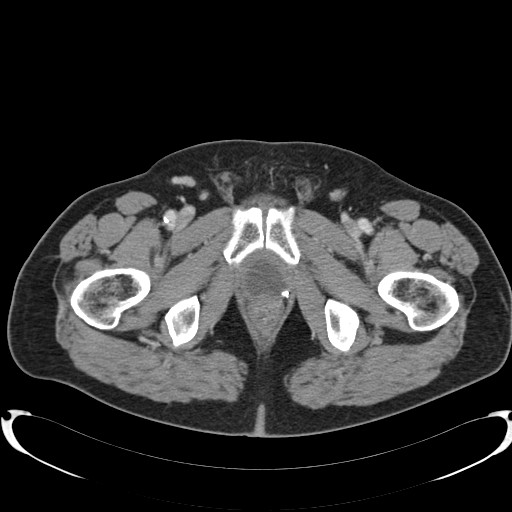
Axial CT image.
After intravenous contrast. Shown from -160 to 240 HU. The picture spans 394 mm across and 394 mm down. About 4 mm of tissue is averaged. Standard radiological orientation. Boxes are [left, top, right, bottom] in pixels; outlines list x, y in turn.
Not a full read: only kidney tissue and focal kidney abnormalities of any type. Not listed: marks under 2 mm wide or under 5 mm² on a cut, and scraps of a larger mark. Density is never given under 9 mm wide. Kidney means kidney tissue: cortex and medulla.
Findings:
This slice is about 20 cm below the level of the kidneys and shows no kidney.